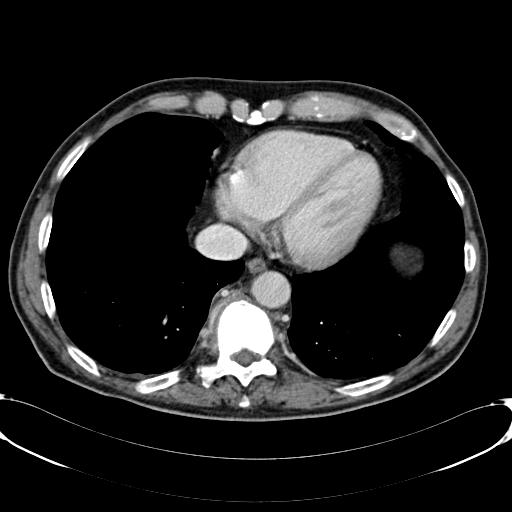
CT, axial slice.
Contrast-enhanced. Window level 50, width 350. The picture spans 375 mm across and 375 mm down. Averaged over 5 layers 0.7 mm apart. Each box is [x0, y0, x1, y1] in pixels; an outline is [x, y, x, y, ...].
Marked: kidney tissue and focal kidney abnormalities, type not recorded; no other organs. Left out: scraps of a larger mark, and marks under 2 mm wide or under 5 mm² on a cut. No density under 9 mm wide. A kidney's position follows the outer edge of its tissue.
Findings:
The slice lies above the level of the kidneys, by about 7 cm; no kidney tissue is cut.